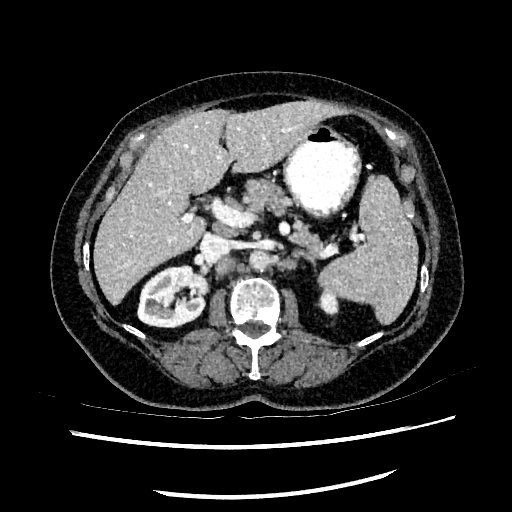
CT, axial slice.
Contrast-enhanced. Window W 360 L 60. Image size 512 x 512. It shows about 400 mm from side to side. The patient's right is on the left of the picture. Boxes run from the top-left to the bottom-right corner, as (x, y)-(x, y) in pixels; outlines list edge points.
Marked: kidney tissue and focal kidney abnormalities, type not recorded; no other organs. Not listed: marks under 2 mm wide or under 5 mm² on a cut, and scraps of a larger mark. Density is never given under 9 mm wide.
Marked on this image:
Right kidney tissue: (135, 264)-(209, 330), at the level of its interpolar region. The left renal parenchyma is at (318, 291)-(341, 317); the slice crosses its upper pole.
Lesion of the right kidney, lateral part, 9 by 8 mm, at (144, 297)-(157, 308).
No focal abnormality is marked in the left kidney on this image.